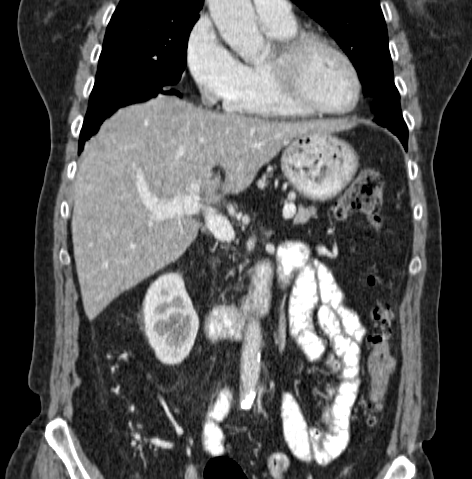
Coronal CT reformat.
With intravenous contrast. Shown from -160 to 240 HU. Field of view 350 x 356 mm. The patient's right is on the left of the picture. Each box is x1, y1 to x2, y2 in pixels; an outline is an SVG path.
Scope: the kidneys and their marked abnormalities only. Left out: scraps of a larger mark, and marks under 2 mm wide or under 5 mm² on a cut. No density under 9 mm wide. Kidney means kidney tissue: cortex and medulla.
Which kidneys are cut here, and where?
Right kidney x1=141 y1=271 x2=201 y2=367. The left kidney is not seen on this cut.
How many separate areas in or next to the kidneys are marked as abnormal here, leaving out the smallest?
None.
No focal abnormality is marked in the right kidney on this image.